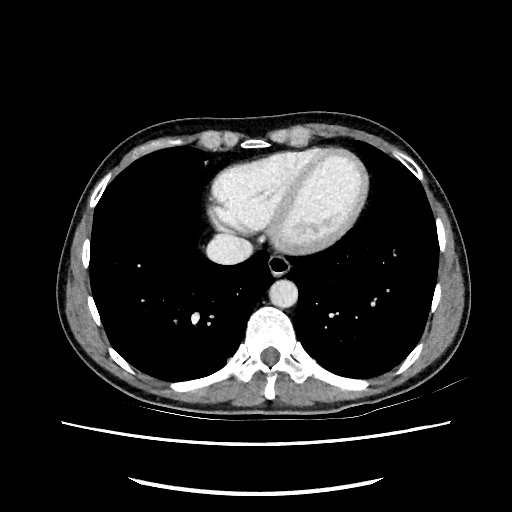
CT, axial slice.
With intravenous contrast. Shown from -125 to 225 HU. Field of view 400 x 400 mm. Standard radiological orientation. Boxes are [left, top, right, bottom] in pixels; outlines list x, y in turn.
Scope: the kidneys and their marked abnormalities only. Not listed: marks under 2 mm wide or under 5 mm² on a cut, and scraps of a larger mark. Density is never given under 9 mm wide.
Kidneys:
No kidney is on this slice, which lies roughly 8 cm above the level of the kidneys.